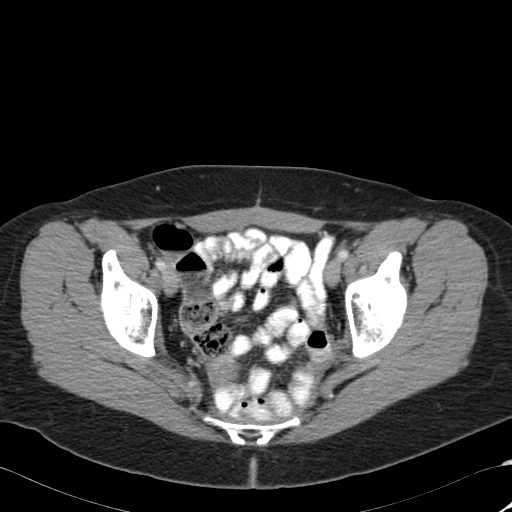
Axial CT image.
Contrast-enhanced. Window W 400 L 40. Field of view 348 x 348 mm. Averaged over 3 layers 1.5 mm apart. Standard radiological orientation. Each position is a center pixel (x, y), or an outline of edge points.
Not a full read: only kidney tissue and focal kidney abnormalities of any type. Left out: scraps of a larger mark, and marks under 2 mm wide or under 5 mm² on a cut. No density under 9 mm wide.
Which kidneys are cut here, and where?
No kidney is on this slice, which lies about 11 cm below the level of the kidneys.
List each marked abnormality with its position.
None.